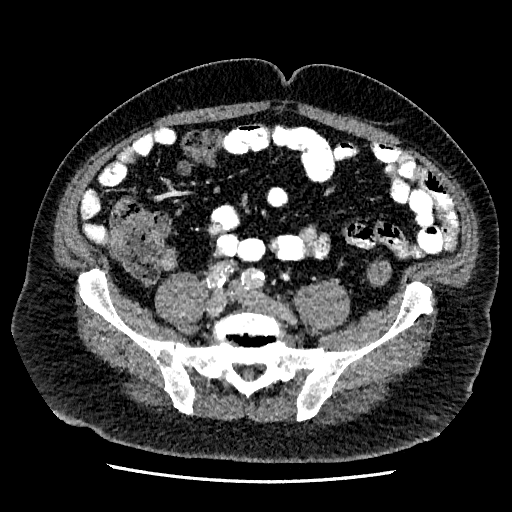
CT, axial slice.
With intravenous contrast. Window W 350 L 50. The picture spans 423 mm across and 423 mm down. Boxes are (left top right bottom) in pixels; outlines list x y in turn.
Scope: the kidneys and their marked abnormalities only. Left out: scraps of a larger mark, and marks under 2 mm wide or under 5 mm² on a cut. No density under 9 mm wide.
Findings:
The slice lies below the level of the kidneys, by roughly 3 cm; no kidney tissue is cut.